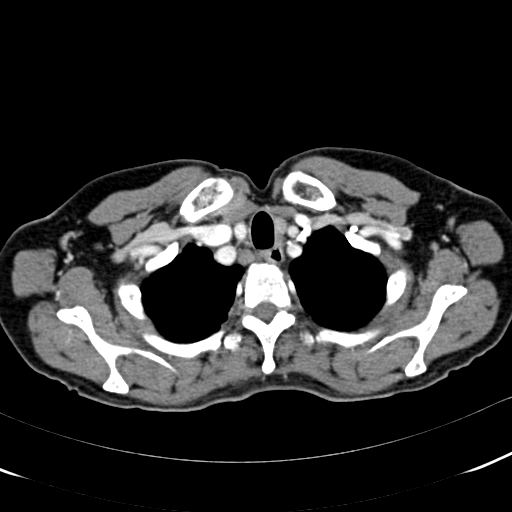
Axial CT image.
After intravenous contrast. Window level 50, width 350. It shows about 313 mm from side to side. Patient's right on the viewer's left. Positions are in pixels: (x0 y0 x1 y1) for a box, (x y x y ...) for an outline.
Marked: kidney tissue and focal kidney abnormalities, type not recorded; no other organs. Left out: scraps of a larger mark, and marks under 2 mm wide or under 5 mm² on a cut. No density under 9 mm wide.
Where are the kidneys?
This slice is about 21 cm above the level of the kidneys and shows no kidney.
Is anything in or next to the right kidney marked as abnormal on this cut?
No.
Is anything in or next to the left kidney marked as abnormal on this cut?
No.